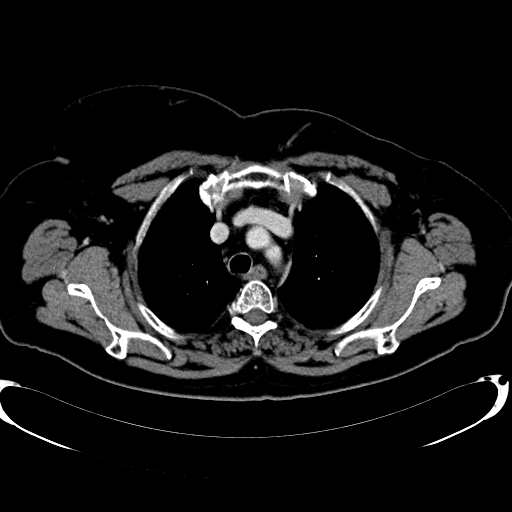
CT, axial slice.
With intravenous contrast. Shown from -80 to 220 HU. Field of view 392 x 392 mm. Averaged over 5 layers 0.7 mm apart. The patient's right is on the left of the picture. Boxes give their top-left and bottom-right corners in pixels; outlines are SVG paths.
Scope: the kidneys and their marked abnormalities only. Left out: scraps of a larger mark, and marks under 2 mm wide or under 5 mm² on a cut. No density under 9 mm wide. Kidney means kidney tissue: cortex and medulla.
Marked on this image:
The slice lies above the level of the kidneys, by roughly 18 cm; no kidney tissue is cut.